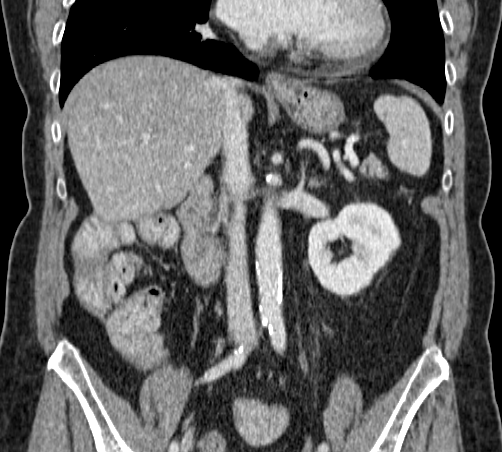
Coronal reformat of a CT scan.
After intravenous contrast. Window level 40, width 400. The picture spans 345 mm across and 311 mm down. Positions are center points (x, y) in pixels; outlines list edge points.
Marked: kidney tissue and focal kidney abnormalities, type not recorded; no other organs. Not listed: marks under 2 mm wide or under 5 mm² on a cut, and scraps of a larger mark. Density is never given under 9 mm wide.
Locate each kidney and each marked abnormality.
No right kidney on this image. Left kidney tissue: outline (356, 201) (370, 201) (372, 203) (375, 203) (376, 205) (379, 205) (387, 212) (393, 223) (397, 225) (398, 248) (394, 252) (387, 264) (374, 276) (365, 288) (352, 295) (338, 295) (331, 290) (324, 288) (318, 281) (313, 271) (308, 257) (309, 234) (315, 223) (323, 223) (327, 220) (336, 220) (347, 205) (349, 205) (350, 203) (354, 203).